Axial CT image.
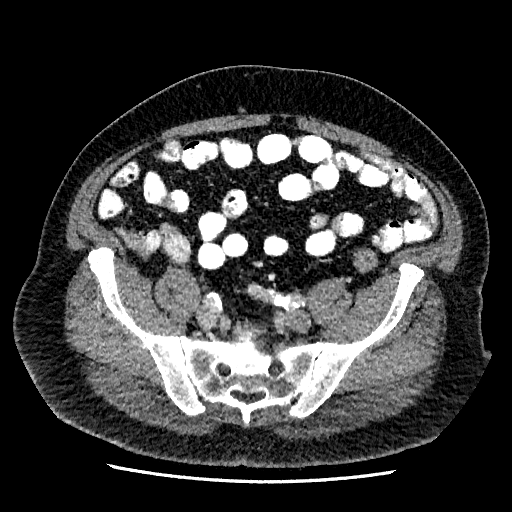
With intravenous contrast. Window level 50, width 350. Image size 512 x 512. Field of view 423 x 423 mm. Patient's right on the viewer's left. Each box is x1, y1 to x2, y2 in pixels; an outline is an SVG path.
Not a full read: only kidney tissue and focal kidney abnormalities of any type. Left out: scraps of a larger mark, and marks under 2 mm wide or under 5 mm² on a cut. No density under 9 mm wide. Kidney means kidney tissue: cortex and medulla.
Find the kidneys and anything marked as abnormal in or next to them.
This slice is roughly 5 cm below the level of the kidneys and shows no kidney.